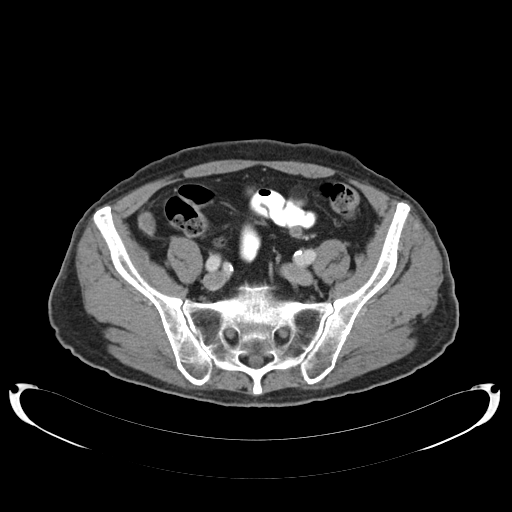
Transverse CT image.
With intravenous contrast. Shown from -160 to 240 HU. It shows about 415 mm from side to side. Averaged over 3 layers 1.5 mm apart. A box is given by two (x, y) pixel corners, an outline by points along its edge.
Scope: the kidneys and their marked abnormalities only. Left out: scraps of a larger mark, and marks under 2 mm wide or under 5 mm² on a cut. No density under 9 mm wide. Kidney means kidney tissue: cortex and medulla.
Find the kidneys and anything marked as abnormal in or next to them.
No kidney is on this slice, which lies roughly 9 cm below the level of the kidneys.